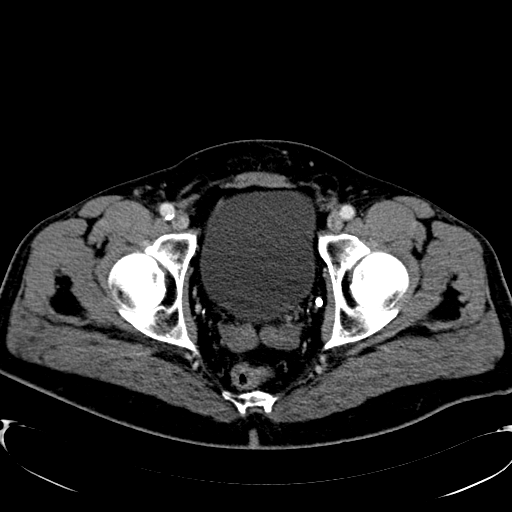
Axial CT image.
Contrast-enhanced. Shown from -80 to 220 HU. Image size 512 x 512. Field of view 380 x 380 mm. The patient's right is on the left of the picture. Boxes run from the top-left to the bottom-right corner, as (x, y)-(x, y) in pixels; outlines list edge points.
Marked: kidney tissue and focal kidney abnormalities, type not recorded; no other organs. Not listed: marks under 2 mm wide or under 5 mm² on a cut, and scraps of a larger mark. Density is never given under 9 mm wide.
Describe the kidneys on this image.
No kidney is on this slice, which lies roughly 17 cm below the level of the kidney.